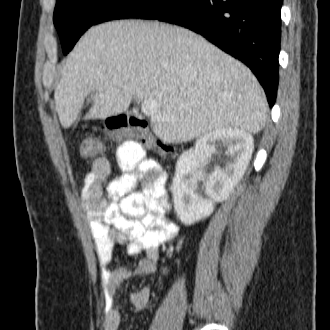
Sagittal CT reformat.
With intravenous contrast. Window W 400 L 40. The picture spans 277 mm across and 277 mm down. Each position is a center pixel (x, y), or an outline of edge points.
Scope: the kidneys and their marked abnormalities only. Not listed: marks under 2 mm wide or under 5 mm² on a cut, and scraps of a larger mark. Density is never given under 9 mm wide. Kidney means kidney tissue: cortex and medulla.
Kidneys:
Right kidney tissue: outline (222, 129) (241, 130) (243, 132) (251, 134) (253, 136) (254, 143) (254, 152) (252, 155) (252, 159) (247, 167) (243, 179) (232, 192) (232, 195) (228, 200) (217, 204) (213, 208) (212, 213) (206, 218) (197, 221) (192, 225) (183, 225) (175, 212) (172, 191) (172, 184) (179, 159) (183, 152) (188, 150) (199, 139) (207, 134).
No focal abnormality is marked in the right kidney on this image.